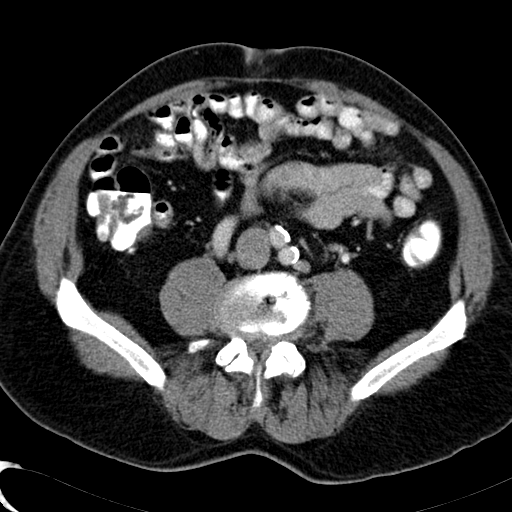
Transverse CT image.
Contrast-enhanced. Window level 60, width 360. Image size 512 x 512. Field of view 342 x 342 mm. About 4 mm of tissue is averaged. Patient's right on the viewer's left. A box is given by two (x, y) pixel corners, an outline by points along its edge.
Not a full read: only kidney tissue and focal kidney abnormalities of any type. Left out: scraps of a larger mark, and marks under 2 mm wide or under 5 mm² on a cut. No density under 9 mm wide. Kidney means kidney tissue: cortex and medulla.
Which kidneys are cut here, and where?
This slice is less than 3 cm below the level of the kidneys and shows no kidney.
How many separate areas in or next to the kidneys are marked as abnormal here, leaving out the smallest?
None.